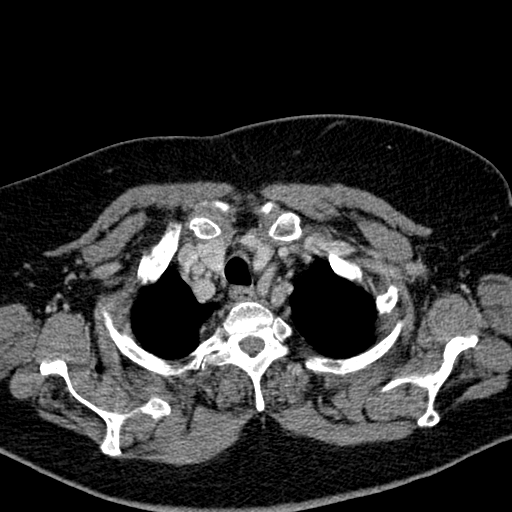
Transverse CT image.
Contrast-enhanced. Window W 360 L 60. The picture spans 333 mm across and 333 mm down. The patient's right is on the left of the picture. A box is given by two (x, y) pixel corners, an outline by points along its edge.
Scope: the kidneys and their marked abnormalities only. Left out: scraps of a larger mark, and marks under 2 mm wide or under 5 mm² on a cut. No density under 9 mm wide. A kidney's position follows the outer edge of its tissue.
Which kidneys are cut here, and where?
The slice lies above the level of the kidneys, by about 22 cm; no kidney tissue is cut.
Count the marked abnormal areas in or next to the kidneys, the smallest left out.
None.